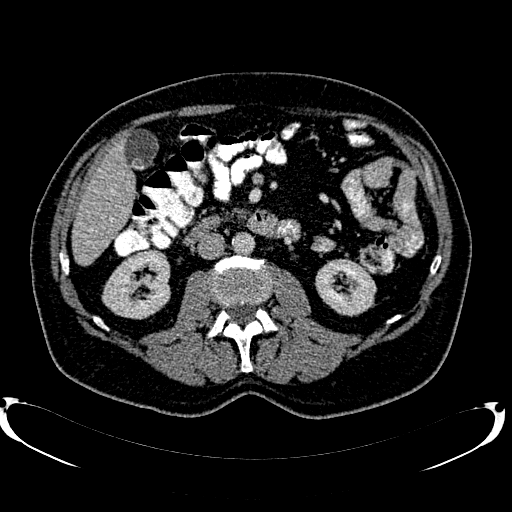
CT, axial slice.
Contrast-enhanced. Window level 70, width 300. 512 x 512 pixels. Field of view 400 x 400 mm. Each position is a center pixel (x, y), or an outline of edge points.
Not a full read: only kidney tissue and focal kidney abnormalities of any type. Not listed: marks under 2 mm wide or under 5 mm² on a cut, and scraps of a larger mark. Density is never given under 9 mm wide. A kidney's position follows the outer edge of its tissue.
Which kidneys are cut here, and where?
Right kidney tissue: outline (144, 251) (157, 251) (166, 257) (166, 260) (169, 264) (169, 300) (165, 304) (165, 306) (162, 307) (159, 311) (155, 314) (146, 317) (145, 319) (133, 319) (132, 317) (116, 314) (113, 310) (109, 309) (103, 304) (105, 285) (108, 282) (111, 274) (118, 266) (121, 265) (124, 261) (128, 260) (131, 256). Left kidney tissue: outline (339, 259) (356, 262) (367, 271) (367, 273) (371, 276) (377, 285) (377, 294) (372, 306) (365, 313) (353, 316) (339, 314) (331, 307) (326, 305) (323, 299) (320, 297) (320, 295) (317, 293) (317, 273) (328, 262), at the level of its lower pole.
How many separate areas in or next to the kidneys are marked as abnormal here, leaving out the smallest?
None.
No focal abnormality is marked in either kidney on this image.